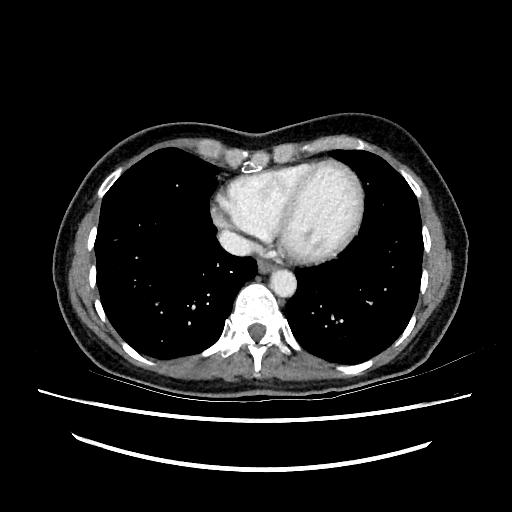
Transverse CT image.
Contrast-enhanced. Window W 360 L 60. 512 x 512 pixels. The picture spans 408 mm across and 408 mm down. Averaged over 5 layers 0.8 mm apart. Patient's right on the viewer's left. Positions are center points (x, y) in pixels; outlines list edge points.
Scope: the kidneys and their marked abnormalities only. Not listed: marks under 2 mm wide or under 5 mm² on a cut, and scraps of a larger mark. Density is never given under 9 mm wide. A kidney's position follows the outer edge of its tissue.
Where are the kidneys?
This slice is about 6 cm above the level of the kidneys and shows no kidney.
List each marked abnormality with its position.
None.